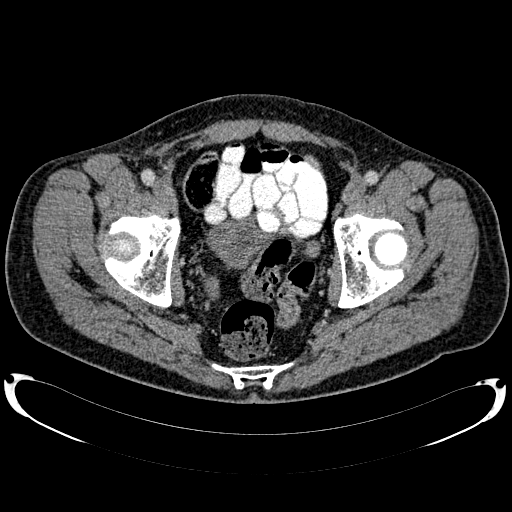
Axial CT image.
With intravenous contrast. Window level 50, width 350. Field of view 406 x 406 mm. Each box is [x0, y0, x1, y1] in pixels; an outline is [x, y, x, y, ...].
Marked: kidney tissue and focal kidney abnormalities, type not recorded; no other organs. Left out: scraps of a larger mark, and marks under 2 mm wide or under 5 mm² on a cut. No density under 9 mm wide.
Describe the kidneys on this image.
No kidney is on this slice, which lies about 16 cm below the level of the kidneys.